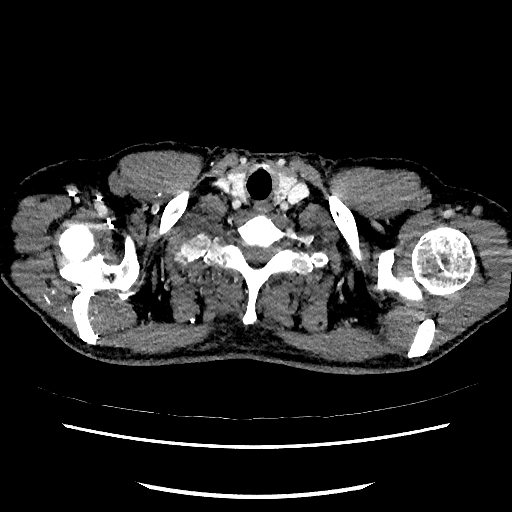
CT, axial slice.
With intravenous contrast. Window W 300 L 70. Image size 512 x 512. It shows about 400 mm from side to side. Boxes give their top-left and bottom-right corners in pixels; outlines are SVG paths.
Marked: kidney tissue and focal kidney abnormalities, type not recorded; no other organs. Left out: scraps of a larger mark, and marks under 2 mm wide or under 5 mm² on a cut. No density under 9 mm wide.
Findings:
This slice is roughly 26 cm above the level of the kidneys and shows no kidney.